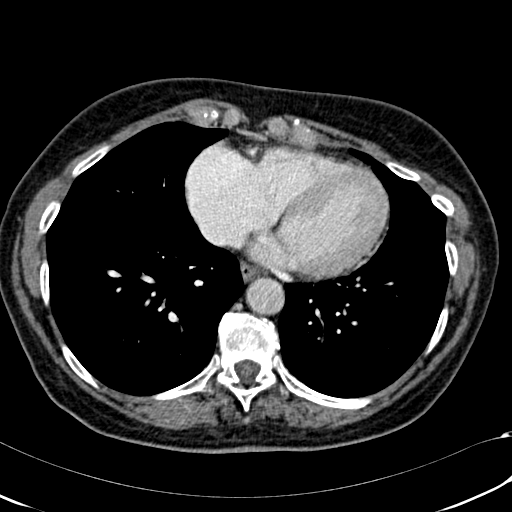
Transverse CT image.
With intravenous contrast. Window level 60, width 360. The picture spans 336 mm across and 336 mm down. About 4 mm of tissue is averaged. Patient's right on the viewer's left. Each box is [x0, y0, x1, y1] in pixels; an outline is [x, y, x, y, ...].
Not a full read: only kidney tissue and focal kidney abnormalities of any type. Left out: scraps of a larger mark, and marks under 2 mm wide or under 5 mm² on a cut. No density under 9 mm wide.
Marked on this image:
No kidney is on this slice, which lies roughly 8 cm above the level of the kidneys.